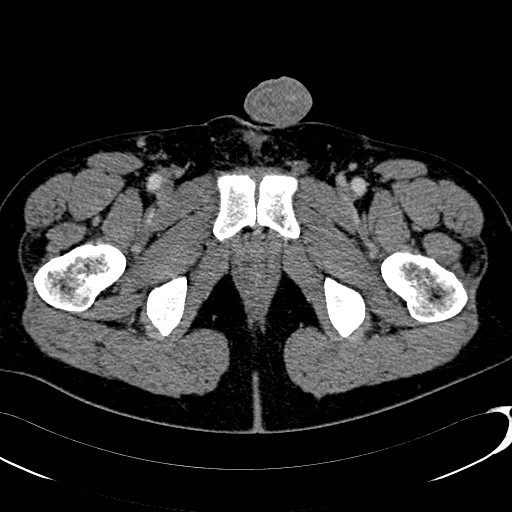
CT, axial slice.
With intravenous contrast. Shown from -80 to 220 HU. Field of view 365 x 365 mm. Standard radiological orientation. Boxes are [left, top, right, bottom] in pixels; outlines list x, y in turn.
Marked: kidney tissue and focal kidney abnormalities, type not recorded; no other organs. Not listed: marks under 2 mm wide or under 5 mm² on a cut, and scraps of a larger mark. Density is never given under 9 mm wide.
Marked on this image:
No kidney is on this slice, which lies about 23 cm below the level of the kidneys.